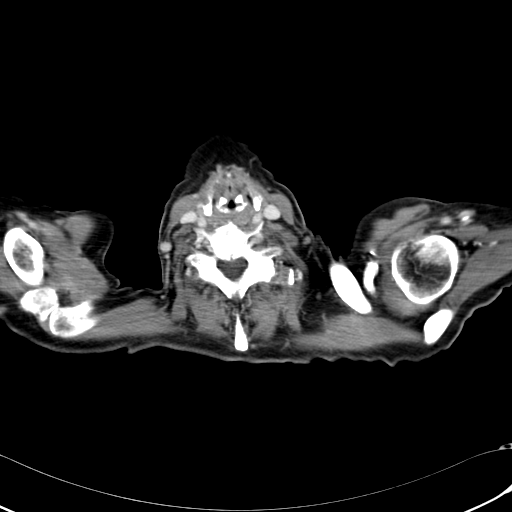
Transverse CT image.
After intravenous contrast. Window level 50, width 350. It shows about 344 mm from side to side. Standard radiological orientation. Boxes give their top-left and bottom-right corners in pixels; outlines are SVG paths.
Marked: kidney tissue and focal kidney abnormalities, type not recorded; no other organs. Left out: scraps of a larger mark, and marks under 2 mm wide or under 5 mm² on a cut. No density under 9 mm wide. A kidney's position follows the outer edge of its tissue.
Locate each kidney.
The slice lies above the level of the kidneys, by roughly 25 cm; no kidney tissue is cut.
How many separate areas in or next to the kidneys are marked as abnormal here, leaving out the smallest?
None.